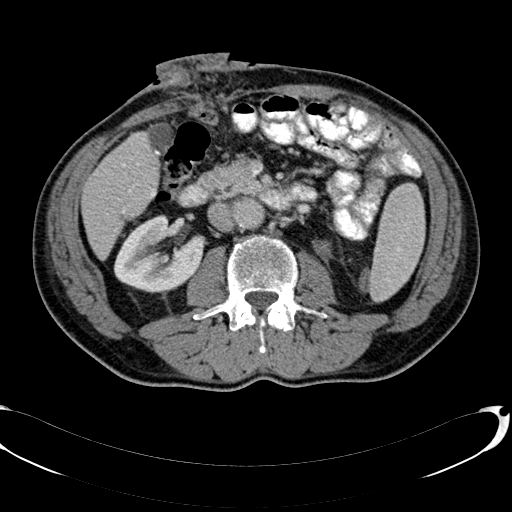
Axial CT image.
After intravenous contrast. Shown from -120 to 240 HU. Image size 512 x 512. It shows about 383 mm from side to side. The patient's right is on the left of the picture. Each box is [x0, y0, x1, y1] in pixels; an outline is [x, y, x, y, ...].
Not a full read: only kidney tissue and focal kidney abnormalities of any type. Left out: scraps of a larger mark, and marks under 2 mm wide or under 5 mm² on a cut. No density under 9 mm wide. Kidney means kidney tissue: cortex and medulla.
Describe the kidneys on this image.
Right kidney tissue: [112, 213, 207, 293], at the level of its middle third. The left renal parenchyma is at [311, 239, 332, 257], at the level of its upper third.
No focal abnormality is marked in either kidney on this image.